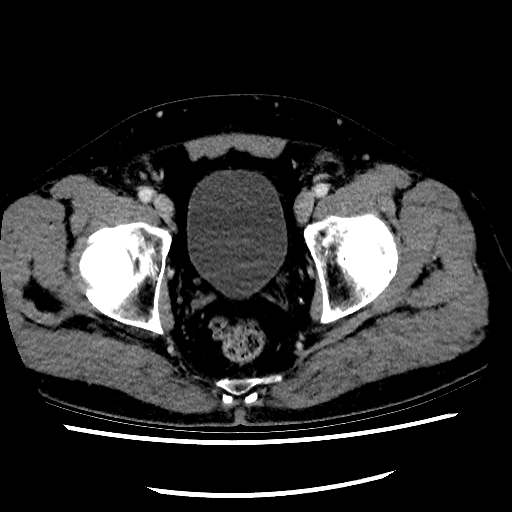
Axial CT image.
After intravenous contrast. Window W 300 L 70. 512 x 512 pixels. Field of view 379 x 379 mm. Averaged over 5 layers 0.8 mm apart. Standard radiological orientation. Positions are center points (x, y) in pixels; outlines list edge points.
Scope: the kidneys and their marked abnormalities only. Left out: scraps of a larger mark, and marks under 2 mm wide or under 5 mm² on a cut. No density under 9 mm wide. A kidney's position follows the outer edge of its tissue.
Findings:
The slice lies below the level of the kidneys, by about 17 cm; no kidney tissue is cut.